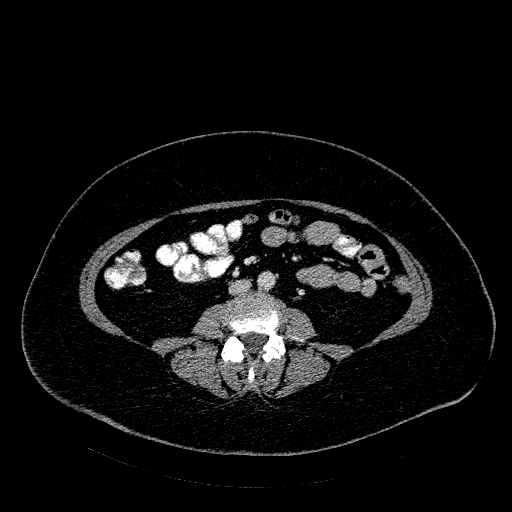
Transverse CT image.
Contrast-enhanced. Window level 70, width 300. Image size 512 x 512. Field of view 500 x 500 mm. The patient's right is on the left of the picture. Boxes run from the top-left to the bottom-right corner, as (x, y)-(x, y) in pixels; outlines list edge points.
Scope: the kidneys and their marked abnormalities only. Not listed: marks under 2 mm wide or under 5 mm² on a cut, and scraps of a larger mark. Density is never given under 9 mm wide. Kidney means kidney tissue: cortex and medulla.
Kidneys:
The slice lies below the level of the kidneys, by less than 3 cm; no kidney tissue is cut.